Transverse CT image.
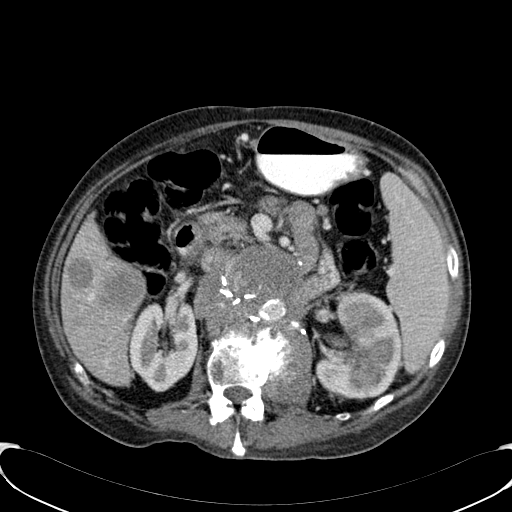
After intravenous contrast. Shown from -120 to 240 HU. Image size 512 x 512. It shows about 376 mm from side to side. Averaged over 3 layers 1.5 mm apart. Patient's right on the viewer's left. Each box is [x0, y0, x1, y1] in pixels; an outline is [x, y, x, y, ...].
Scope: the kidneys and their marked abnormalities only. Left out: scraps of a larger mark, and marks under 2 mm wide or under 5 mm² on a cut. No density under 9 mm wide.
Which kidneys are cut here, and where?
Right kidney [130, 304, 200, 393]. The left renal parenchyma is at [315, 293, 403, 399], cut through its middle third.
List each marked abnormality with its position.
No abnormality is recorded in either kidney on this cut.